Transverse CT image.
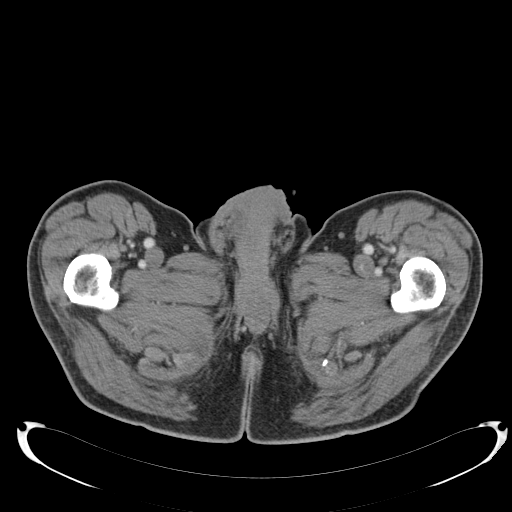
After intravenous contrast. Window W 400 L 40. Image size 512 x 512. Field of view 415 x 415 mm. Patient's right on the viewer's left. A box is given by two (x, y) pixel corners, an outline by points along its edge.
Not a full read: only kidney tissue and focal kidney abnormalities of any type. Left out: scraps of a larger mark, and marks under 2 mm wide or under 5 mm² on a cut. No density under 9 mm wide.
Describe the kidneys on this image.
The slice lies below the level of the kidneys, by roughly 24 cm; no kidney tissue is cut.